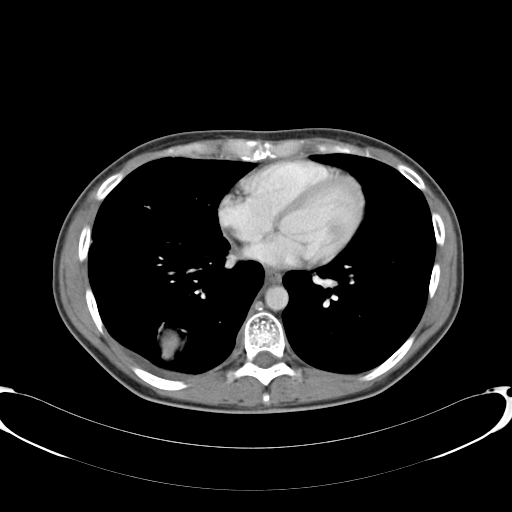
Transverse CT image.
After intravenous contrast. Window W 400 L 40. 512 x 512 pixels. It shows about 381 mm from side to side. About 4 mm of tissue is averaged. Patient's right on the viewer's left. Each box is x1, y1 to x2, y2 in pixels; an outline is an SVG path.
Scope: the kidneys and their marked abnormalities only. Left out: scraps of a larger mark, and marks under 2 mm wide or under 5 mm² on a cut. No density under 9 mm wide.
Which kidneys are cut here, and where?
This slice is roughly 8 cm above the level of the kidneys and shows no kidney.
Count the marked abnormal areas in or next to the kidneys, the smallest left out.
None.